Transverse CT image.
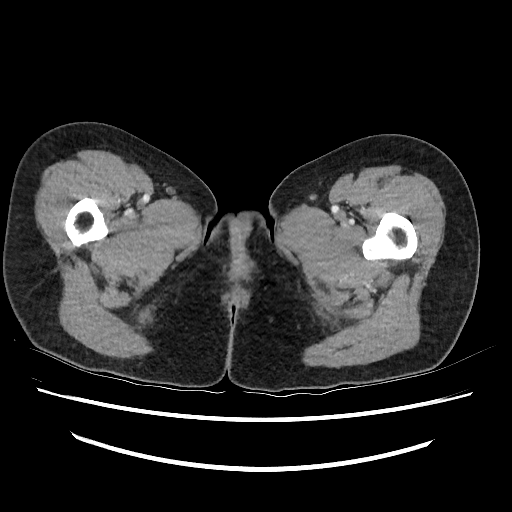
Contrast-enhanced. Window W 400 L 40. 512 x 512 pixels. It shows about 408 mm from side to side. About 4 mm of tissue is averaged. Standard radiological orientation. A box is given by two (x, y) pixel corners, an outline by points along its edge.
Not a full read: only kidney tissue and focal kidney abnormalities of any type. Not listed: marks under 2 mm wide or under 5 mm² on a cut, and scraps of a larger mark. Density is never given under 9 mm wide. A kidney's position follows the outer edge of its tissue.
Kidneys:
No kidney is on this slice, which lies roughly 27 cm below the level of the kidneys.